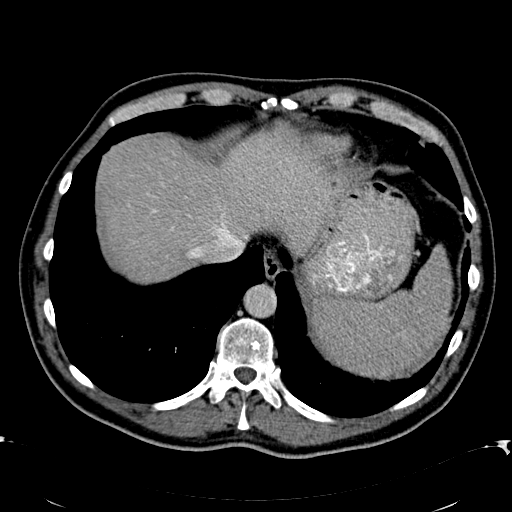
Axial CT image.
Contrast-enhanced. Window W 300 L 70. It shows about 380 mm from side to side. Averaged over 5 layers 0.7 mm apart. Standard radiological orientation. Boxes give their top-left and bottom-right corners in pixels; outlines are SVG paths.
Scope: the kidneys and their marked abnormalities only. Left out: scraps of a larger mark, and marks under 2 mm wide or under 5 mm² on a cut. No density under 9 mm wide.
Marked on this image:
This slice is less than 3 cm above the level of the kidneys and shows no kidney.